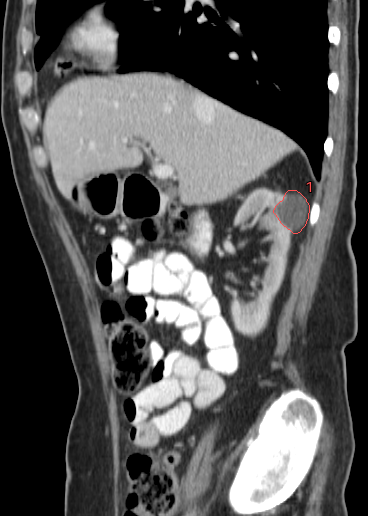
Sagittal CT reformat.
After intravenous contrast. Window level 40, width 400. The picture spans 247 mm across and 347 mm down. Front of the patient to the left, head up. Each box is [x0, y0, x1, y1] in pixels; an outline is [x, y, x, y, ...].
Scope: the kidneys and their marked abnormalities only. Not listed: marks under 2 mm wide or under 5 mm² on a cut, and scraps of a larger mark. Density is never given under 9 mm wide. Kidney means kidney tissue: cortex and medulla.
Right kidney tissue: outline [258, 188, 277, 190, 281, 194, 285, 195, 285, 200, 277, 207, 275, 211, 282, 222, 291, 230, 290, 245, 286, 260, 286, 268, 279, 290, 271, 303, 270, 314, 267, 323, 260, 331, 254, 334, 243, 334, 238, 331, 233, 319, 233, 302, 235, 300, 244, 304, 254, 298, 257, 295, 257, 292, 262, 289, 268, 256, 272, 244, 270, 231, 258, 221, 251, 221, 248, 223, 235, 223, 237, 214, 244, 201, 249, 197, 250, 194, 253, 193, 254, 190].
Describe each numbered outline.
1. The right kidney has an abnormality of 2.7 x 2.2 cm, posterior upper pole, average density 10 HU, near water density, hypodense to the adjacent parenchyma (105 HU).